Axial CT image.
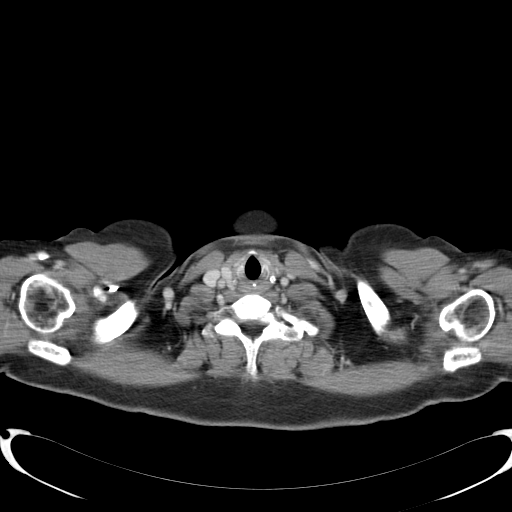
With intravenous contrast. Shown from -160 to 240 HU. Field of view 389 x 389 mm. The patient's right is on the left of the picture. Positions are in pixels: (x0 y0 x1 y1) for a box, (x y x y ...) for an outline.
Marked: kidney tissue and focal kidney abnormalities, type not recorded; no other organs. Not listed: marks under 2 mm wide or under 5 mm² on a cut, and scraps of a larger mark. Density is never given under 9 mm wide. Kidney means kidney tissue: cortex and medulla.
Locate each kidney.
No kidney is on this slice, which lies about 26 cm above the level of the kidneys.
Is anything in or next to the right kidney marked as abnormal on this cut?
No.
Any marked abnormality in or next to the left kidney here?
No.